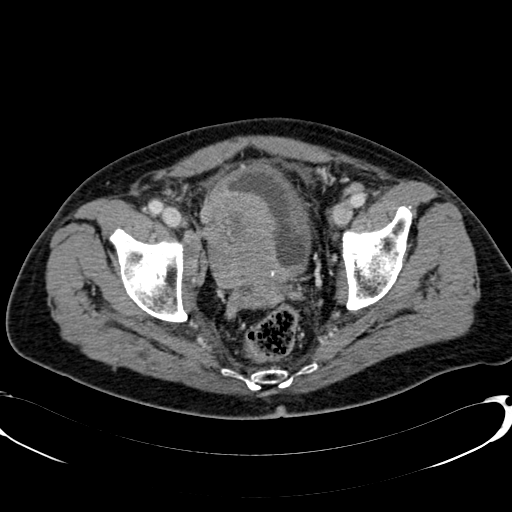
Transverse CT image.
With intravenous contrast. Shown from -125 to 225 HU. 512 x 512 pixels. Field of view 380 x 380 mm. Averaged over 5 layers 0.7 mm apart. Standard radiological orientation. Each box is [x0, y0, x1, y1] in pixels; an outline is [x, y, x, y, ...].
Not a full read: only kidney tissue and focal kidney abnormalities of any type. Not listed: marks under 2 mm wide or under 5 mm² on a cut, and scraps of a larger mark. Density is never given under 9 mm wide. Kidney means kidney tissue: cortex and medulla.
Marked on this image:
No kidney is on this slice, which lies roughly 15 cm below the level of the kidneys.